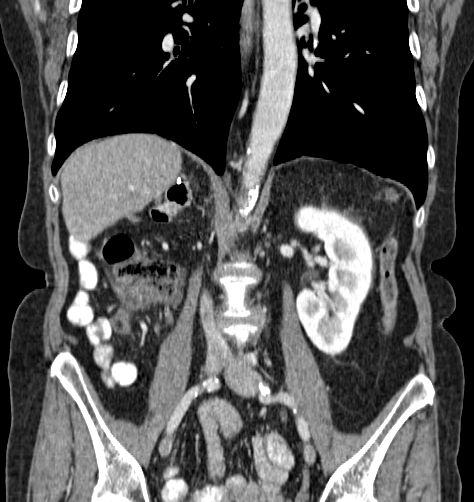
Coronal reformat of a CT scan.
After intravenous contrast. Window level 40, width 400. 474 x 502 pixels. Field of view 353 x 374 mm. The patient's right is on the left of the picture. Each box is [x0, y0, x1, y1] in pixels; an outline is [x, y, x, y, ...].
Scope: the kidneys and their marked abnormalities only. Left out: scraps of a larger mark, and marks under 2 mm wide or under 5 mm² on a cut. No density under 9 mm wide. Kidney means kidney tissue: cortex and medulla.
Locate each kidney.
The right kidney is not seen on this cut. Left kidney [295, 206, 374, 358].
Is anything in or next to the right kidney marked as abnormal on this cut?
No.
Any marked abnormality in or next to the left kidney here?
No. No focal abnormality is marked in the left kidney on this image.